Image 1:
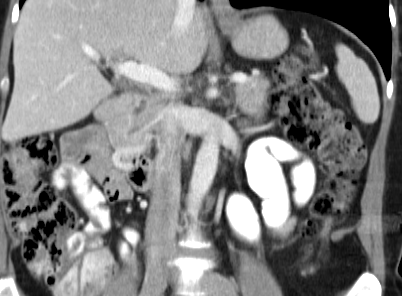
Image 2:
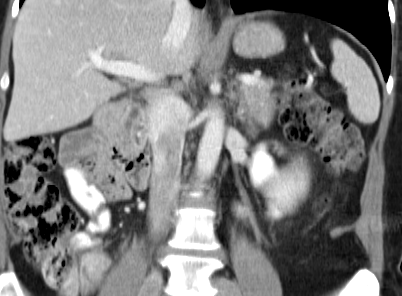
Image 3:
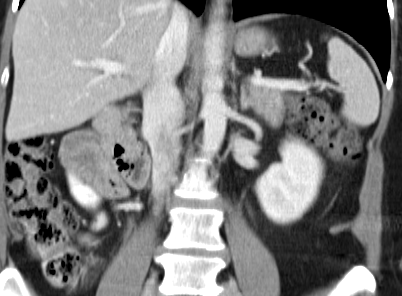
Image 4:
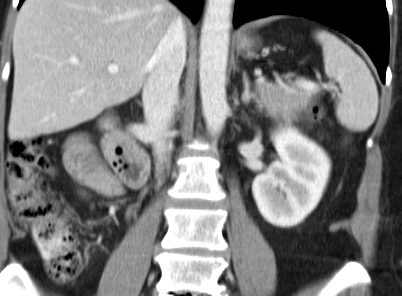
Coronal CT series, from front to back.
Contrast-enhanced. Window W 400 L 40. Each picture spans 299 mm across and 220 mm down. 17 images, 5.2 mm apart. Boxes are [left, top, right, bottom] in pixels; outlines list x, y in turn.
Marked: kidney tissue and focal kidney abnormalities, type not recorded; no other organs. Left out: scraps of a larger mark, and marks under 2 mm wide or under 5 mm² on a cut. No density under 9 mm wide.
The left kidney comes into view on image 2. On image 3, left kidney [254, 139, 325, 226]. Images 1 to 4: no lesion recorded.
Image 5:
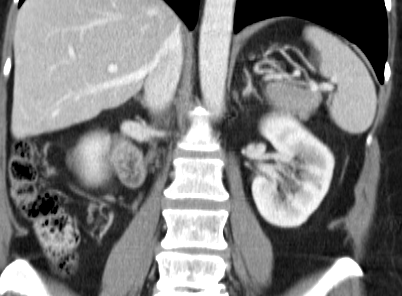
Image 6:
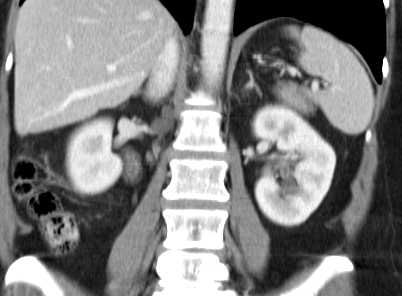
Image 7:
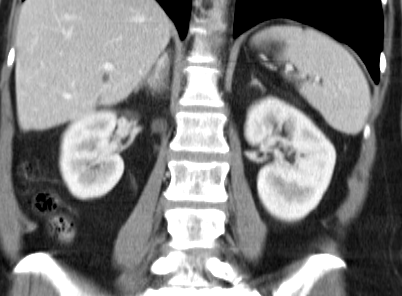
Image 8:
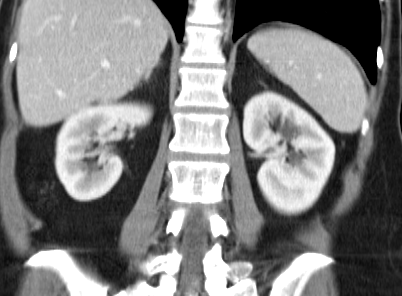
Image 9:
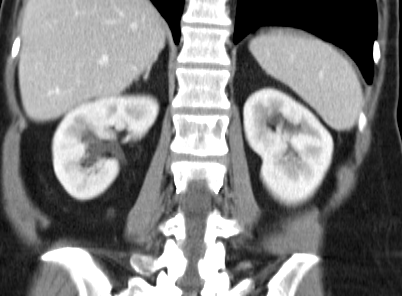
The right kidney comes into view on image 5. On image 6, right kidney [66, 117, 123, 197] and left kidney [251, 104, 338, 228]. Images 5 to 9: no lesion recorded.
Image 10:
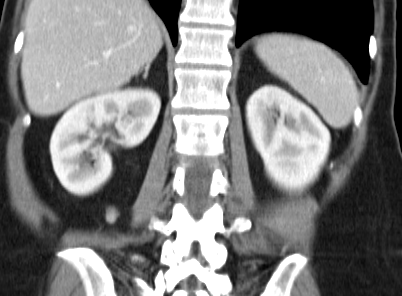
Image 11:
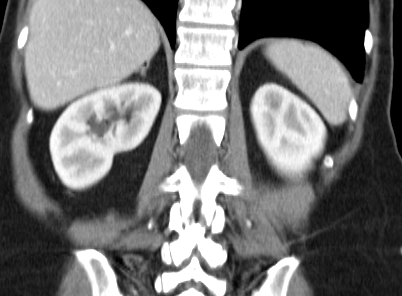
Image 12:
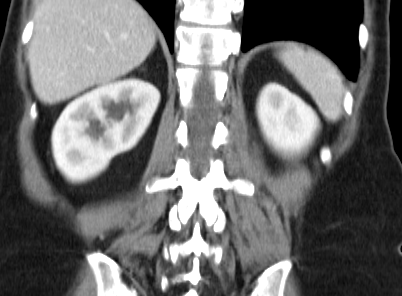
On image 10, right kidney [47, 89, 162, 198] and left kidney [244, 83, 332, 192]. No lesion is marked on images 10 to 12.
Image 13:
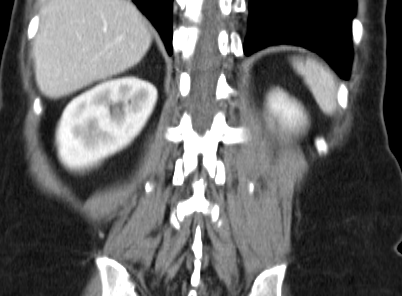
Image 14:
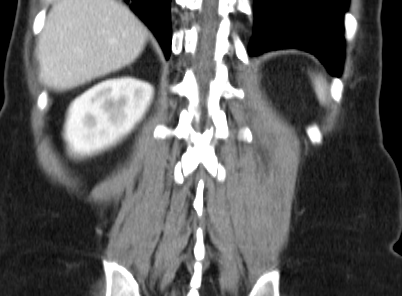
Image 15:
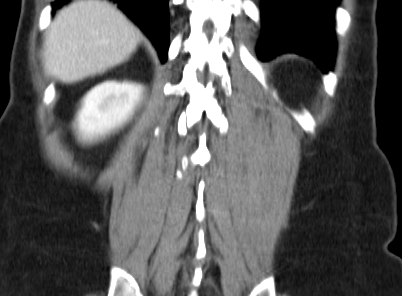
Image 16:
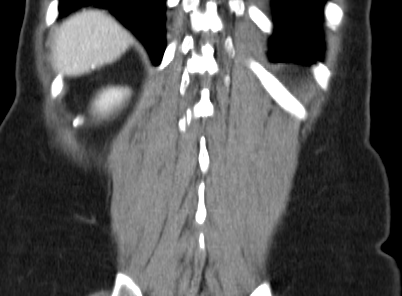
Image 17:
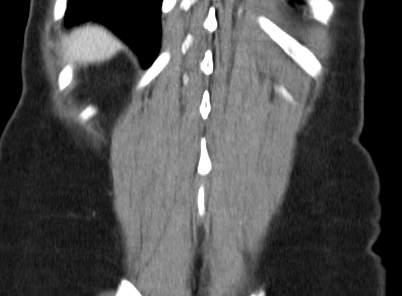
On image 15, right kidney [74, 80, 145, 143]. Images 13 to 17: no lesion recorded. Left kidney: last seen on image 13. Right kidney: last seen on image 16.
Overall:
The right kidney measures about 11 cm from pole to pole (tissue volume about 150 mL), with no marked lesions.
The left kidney measures about 11.5 cm from pole to pole (tissue volume about 160 mL), with no marked lesions.